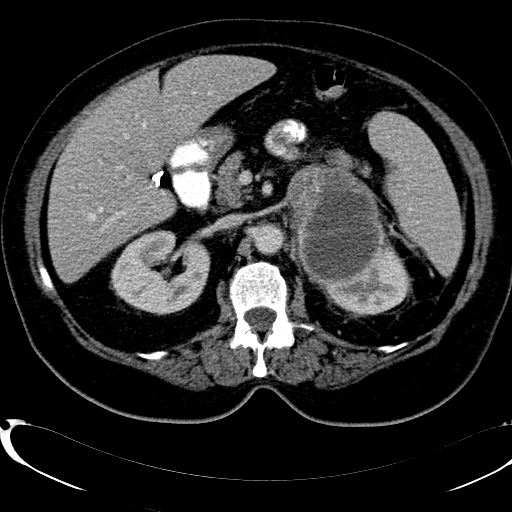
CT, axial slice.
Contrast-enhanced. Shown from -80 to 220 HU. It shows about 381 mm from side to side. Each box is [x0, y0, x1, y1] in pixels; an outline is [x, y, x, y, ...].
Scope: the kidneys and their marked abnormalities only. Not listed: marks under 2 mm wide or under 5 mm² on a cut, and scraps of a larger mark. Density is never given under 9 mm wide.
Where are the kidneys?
Right kidney tissue: outline [156, 231, 172, 232, 175, 235, 175, 246, 173, 247, 172, 253, 169, 254, 167, 258, 161, 259, 157, 262, 147, 261, 145, 263, 146, 265, 154, 273, 159, 273, 166, 282, 172, 284, 177, 279, 177, 277, 187, 269, 187, 266, 185, 265, 185, 255, 187, 254, 187, 250, 189, 247, 194, 243, 199, 243, 200, 245, 206, 247, 211, 258, 211, 266, 210, 271, 208, 272, 206, 285, 204, 286, 200, 296, 187, 308, 177, 310, 176, 312, 172, 313, 149, 313, 145, 310, 136, 308, 135, 306, 130, 305, 123, 298, 118, 296, 113, 284, 111, 284, 111, 276, 114, 265, 116, 264, 117, 259, 121, 256, 126, 247, 130, 243, 136, 241, 138, 238]; the slice crosses its mid portion. Left kidney tissue: outline [384, 251, 387, 251, 388, 253, 394, 253, 399, 258, 404, 269, 406, 270, 407, 276, 409, 277, 409, 293, 399, 305, 397, 305, 395, 308, 388, 310, 387, 312, 360, 316, 359, 314, 349, 312, 348, 310, 341, 308, 329, 297, 327, 291, 325, 290, 330, 282, 341, 281, 361, 272, 371, 261, 371, 259, 375, 256, 376, 253, 383, 253].
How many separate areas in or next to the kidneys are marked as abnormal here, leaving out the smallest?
One.
Mass next to the left kidney, 88 x 63 mm, outline [312, 166, 331, 166, 351, 175, 368, 192, 374, 202, 376, 210, 379, 225, 379, 239, 376, 251, 372, 259, 362, 272, 338, 282, 324, 281, 312, 275, 307, 269, 302, 259, 299, 247, 298, 213, 296, 206, 289, 193, 289, 188, 292, 179, 301, 170]; more likely adrenal than renal; average density 35 HU, lower than the kidney tissue beside it (about 95 HU).
No focal abnormality is marked in the right kidney on this image.